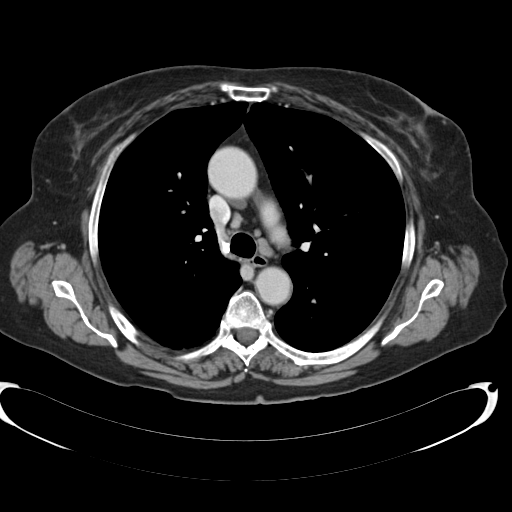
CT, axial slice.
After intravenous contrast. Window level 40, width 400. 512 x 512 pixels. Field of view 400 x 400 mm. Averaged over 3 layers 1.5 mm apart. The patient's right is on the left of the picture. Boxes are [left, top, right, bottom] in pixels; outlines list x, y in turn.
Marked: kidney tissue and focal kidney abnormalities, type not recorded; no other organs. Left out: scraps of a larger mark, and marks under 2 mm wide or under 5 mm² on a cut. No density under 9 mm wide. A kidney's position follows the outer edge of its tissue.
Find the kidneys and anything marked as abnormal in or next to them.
This slice is roughly 19 cm above the level of the kidneys and shows no kidney.